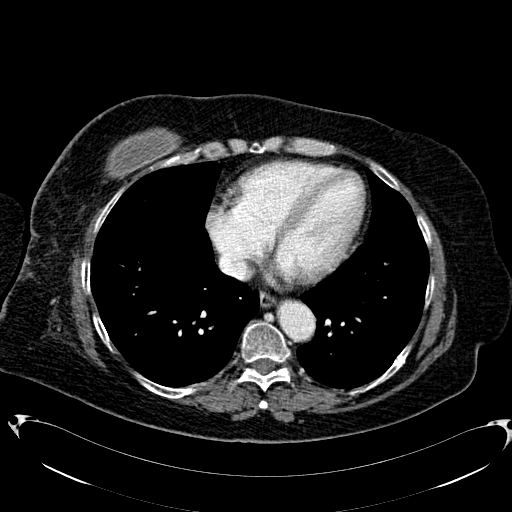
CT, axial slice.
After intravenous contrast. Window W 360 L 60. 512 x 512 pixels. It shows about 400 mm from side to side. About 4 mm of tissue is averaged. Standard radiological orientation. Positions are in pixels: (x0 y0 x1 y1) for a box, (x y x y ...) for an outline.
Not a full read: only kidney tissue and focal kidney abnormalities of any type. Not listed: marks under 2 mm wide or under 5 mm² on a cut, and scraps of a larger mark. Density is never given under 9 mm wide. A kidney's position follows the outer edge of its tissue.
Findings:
No kidney is on this slice, which lies roughly 9 cm above the level of the kidneys.